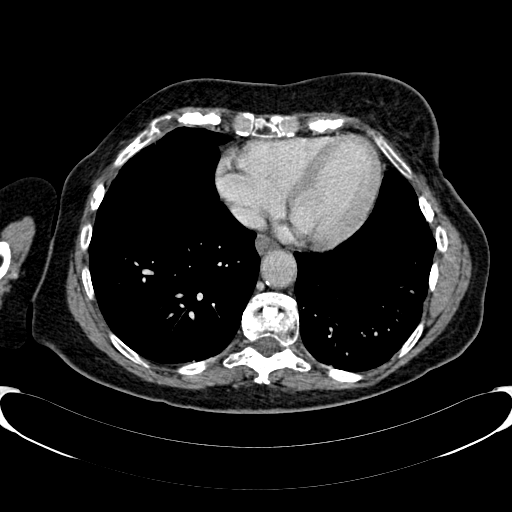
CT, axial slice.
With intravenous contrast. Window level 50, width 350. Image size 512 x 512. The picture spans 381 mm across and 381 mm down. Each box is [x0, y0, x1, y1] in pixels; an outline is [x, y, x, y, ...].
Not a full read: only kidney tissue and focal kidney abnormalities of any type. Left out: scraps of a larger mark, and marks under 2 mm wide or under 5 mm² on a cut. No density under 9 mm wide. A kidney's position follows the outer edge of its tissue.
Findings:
This slice is roughly 3 cm above the level of the kidneys and shows no kidney.